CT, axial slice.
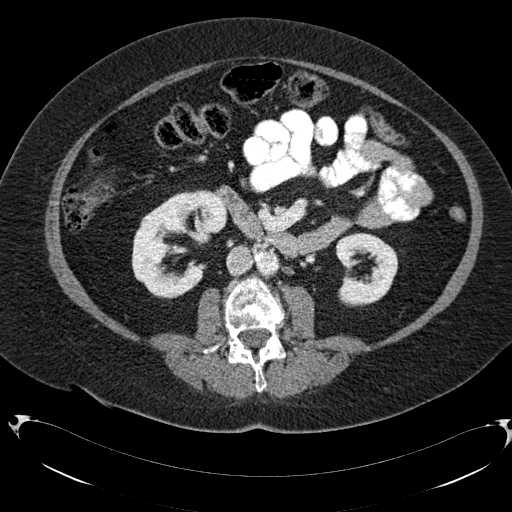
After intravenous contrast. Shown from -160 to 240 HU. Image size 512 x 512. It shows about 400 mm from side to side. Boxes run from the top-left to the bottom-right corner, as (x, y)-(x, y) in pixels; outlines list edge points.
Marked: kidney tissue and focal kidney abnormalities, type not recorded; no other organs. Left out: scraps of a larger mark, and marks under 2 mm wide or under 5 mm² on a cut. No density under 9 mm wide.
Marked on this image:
The right renal parenchyma is at (130, 190)-(228, 299). Left kidney (334, 232)-(400, 307).
No focal abnormality is marked in the right kidney on this image.